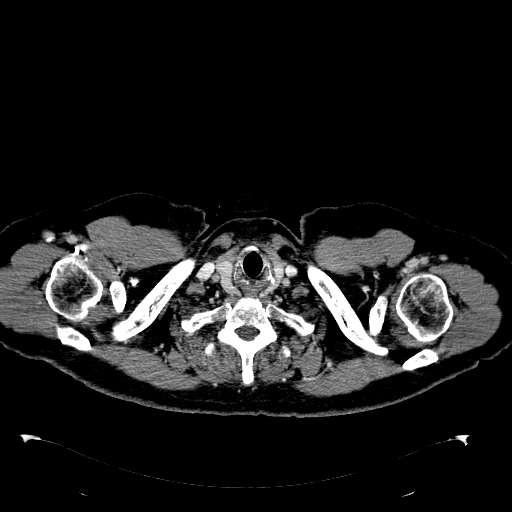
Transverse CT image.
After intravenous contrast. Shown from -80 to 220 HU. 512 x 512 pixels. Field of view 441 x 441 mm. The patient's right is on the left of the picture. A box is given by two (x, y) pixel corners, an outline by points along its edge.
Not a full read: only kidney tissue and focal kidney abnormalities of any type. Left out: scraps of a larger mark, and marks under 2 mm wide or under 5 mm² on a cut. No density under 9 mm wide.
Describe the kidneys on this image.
No kidney is on this slice, which lies roughly 25 cm above the level of the kidneys.